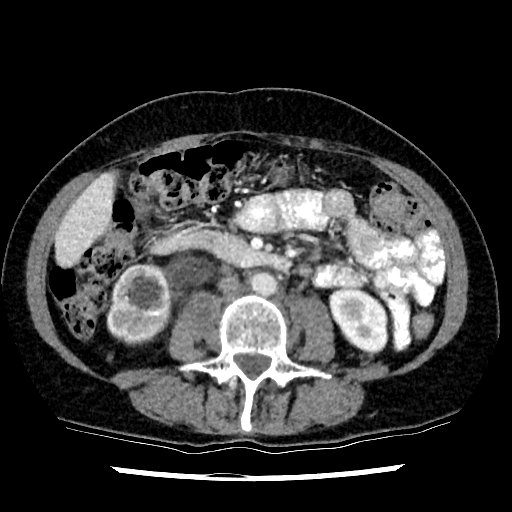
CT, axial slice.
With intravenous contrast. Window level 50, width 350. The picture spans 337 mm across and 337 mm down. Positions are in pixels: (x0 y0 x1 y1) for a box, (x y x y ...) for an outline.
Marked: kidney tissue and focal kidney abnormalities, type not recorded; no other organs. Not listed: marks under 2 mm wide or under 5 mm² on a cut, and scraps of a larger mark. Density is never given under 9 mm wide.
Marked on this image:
Right kidney tissue: (106 262 174 347); the slice crosses its lower pole. The left renal parenchyma is at (328 287 389 356), at the level of its lower pole.
No focal abnormality is marked in either kidney on this image.